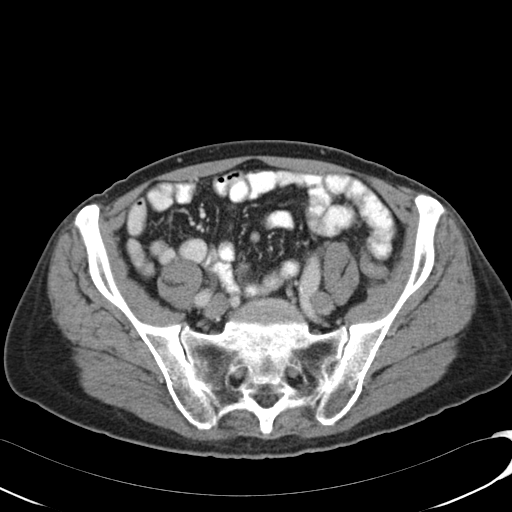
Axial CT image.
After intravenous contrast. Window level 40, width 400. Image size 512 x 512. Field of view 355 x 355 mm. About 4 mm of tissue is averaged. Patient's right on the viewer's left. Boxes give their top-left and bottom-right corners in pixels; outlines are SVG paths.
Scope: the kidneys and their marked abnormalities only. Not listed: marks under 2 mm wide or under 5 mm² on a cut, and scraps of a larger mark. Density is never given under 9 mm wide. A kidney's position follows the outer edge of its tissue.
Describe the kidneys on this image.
This slice is about 8 cm below the level of the kidneys and shows no kidney.